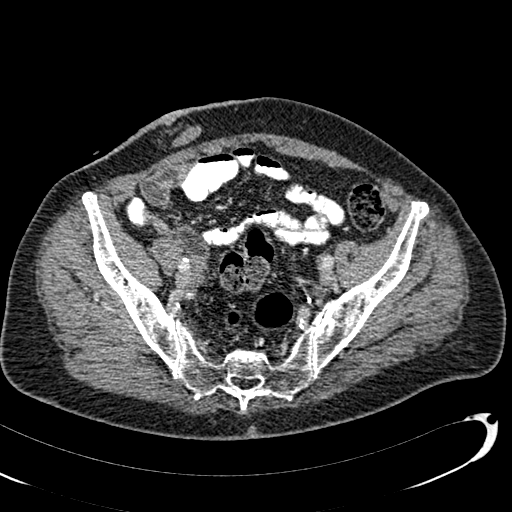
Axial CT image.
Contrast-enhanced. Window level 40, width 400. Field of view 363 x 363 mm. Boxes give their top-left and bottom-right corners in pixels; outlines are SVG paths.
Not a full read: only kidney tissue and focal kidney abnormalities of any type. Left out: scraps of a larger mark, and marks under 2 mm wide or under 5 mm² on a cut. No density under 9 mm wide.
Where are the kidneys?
The slice lies below the level of the kidneys, by about 7 cm; no kidney tissue is cut.
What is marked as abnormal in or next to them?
None.